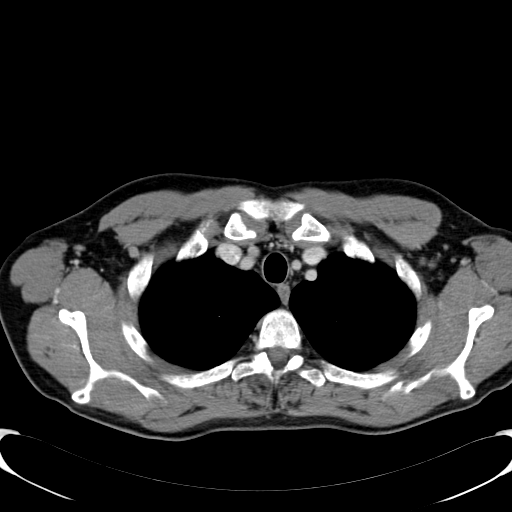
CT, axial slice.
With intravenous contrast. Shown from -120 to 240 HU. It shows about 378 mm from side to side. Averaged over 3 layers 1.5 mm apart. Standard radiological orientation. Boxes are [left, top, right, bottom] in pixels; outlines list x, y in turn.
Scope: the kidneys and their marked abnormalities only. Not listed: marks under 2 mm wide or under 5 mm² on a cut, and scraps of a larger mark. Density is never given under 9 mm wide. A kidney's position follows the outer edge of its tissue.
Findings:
This slice is about 26 cm above the level of the kidney and shows no kidney.